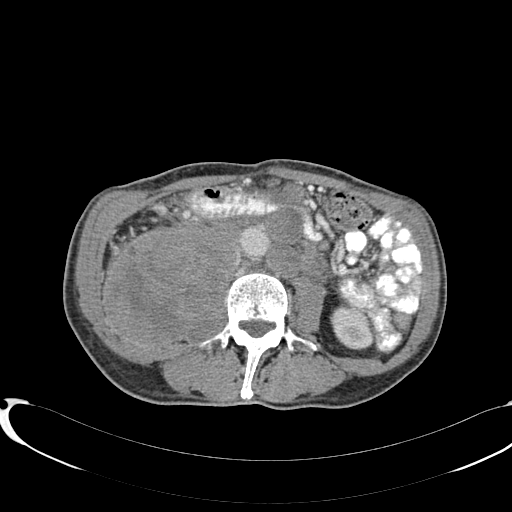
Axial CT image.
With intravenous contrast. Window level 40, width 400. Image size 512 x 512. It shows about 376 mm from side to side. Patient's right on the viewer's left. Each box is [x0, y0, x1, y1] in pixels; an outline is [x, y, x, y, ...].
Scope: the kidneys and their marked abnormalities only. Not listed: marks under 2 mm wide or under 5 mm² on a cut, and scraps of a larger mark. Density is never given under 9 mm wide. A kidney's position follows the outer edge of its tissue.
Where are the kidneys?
No right kidney on this image. Left kidney [328, 306, 374, 352], cut through its lower pole.
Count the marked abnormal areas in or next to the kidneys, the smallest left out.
None.
No focal abnormality is marked in the left kidney on this image.